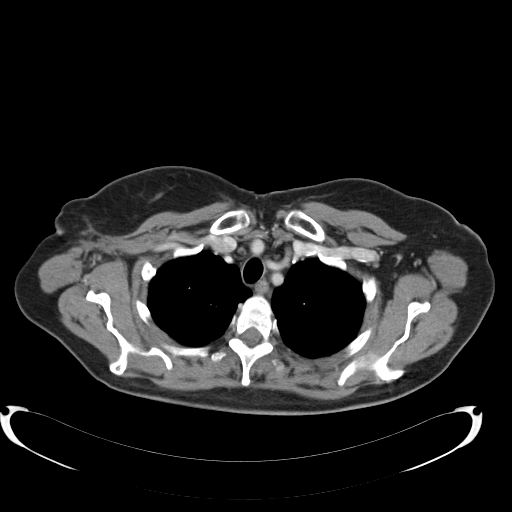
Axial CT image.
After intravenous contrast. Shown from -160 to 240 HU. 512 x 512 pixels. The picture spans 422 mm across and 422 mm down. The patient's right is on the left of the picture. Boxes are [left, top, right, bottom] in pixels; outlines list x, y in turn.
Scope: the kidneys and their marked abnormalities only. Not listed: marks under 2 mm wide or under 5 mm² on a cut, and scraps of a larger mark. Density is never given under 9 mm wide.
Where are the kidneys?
This slice is about 20 cm above the level of the kidneys and shows no kidney.
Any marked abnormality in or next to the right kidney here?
No.
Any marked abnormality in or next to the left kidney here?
No.